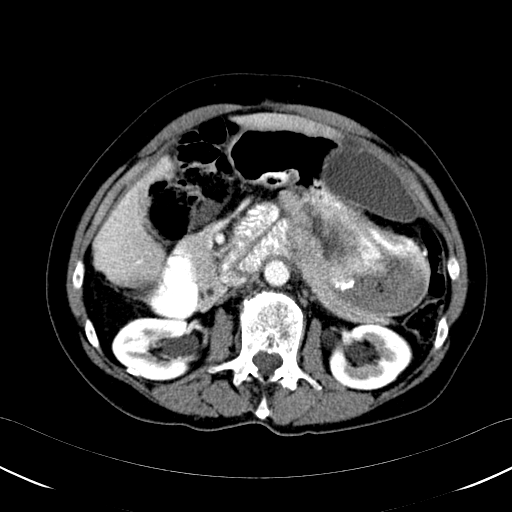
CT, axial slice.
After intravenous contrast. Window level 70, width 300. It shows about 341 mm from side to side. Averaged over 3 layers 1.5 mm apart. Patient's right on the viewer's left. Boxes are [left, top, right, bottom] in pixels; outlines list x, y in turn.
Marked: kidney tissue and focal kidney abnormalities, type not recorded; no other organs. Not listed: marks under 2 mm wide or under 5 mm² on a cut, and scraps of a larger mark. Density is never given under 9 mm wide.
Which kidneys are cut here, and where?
The right renal parenchyma is at [110, 317, 189, 382], at the level of its middle third. Left kidney tissue: [328, 322, 413, 392].
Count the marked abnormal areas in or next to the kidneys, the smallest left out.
None.
No abnormality is recorded in either kidney on this cut.